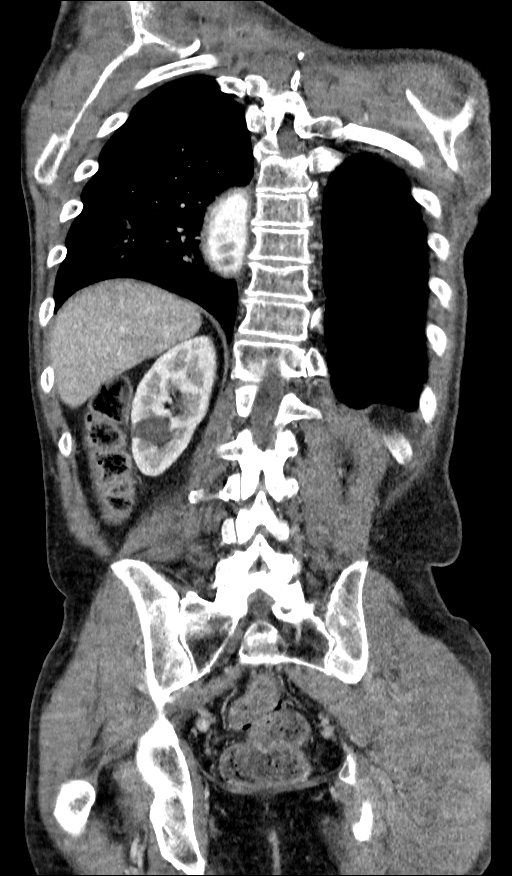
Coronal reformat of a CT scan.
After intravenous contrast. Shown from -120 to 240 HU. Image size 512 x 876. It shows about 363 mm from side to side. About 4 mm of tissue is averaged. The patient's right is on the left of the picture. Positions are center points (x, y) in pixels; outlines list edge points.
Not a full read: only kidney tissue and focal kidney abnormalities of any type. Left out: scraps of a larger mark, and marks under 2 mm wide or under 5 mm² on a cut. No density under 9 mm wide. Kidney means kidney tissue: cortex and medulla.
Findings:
Right kidney tissue: outline (198, 336) (206, 336) (210, 339) (213, 345) (215, 355) (214, 381) (205, 416) (193, 431) (187, 446) (176, 461) (163, 474) (159, 476) (146, 475) (141, 471) (135, 462) (132, 450) (132, 437) (134, 436) (150, 442) (159, 449) (164, 448) (167, 445) (167, 441) (171, 433) (171, 422) (181, 409) (182, 393) (178, 389) (172, 389) (169, 392) (170, 399) (165, 403) (162, 414) (157, 416) (151, 412) (147, 417) (143, 418) (136, 424) (133, 430) (131, 414) (134, 396) (141, 380) (160, 356) (182, 341) (191, 337). The left kidney is not seen on this cut.
[{"finding": "lesion", "kidney": "right", "site": "lateral part", "size": "2.9 x 2.7 cm", "density": "average density 15 HU, near water density", "location": "center (152, 430)"}]